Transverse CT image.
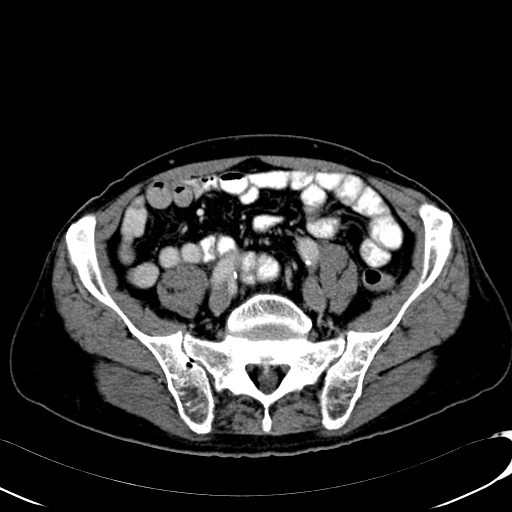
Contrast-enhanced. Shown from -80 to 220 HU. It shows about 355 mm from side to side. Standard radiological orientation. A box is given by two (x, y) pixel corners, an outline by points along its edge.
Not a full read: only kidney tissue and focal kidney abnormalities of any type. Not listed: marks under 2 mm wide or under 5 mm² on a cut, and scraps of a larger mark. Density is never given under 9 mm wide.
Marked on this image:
No kidney is on this slice, which lies roughly 6 cm below the level of the kidneys.